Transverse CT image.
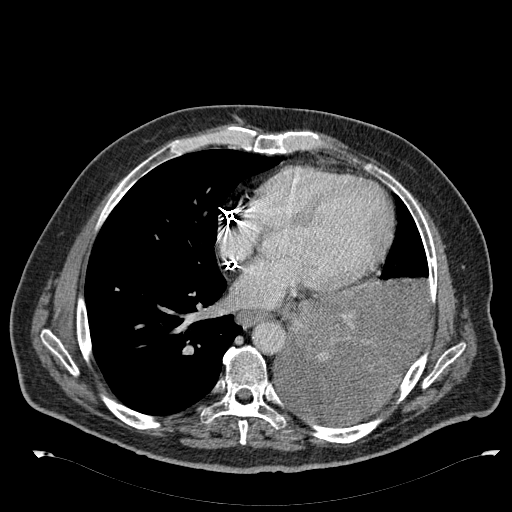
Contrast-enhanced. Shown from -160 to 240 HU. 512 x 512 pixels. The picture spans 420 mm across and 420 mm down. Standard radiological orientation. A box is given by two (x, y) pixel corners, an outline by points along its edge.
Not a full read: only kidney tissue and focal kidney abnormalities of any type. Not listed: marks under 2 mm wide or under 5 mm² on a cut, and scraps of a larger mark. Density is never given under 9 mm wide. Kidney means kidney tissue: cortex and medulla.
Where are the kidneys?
The slice lies above the level of the kidneys, by about 12 cm; no kidney tissue is cut.
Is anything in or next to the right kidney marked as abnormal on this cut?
No.
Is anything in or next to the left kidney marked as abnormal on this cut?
No.